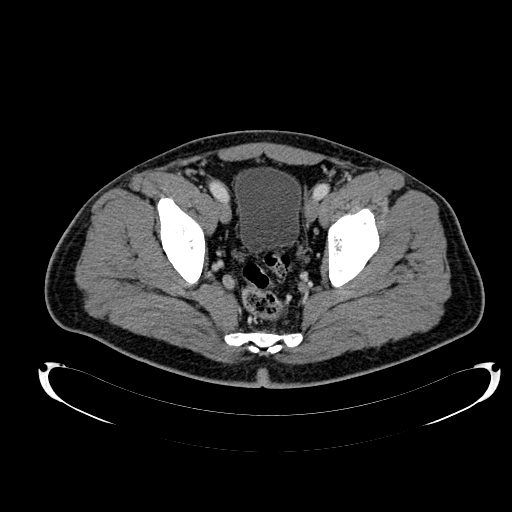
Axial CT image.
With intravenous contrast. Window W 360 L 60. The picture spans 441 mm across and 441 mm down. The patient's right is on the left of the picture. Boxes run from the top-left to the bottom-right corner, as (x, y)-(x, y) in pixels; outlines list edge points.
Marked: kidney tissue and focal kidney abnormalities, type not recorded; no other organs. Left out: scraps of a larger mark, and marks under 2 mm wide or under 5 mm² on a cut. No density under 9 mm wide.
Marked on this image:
The slice lies below the level of the kidneys, by about 13 cm; no kidney tissue is cut.